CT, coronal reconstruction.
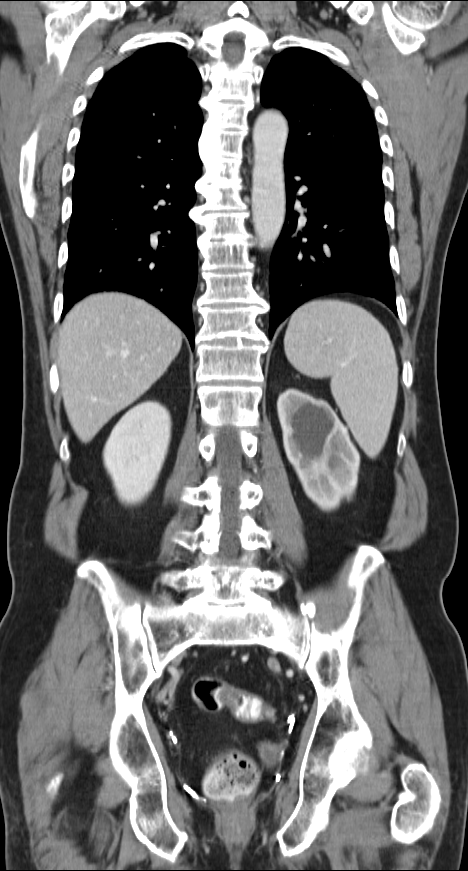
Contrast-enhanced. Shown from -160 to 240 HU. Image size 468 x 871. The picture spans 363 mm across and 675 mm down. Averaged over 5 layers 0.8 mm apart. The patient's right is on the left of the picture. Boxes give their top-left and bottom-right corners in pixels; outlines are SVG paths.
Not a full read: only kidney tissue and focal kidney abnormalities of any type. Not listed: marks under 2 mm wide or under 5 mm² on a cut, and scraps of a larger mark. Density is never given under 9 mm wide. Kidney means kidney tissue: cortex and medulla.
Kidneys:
Right kidney tissue: x1=101 y1=400 x2=172 y2=505. The left renal parenchyma is at x1=275 y1=387 x2=362 y2=513.
No abnormality is recorded in either kidney on this cut.